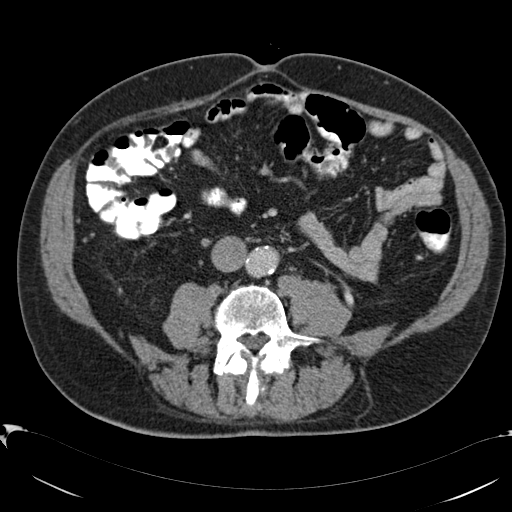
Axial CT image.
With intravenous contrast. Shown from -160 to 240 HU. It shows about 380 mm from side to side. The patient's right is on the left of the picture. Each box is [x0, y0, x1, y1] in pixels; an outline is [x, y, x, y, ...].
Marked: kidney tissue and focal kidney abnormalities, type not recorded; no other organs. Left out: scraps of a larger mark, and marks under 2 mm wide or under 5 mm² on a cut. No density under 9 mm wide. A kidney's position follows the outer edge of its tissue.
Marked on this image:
The slice lies below the level of the kidney, by less than 3 cm; no kidney tissue is cut.